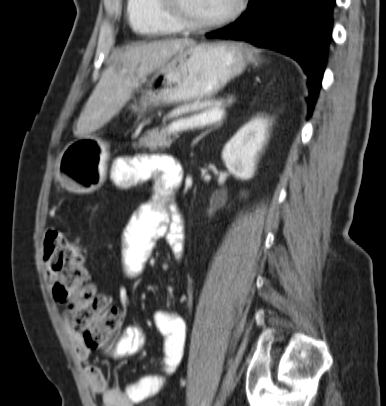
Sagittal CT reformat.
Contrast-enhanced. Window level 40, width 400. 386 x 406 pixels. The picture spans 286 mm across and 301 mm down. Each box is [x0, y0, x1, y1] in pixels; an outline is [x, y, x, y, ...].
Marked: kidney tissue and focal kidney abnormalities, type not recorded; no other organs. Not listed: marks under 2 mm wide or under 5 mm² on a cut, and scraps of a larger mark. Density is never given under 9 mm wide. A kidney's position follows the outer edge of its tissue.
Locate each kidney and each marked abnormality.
Left kidney [219, 113, 273, 182].
No focal abnormality is marked in the left kidney on this image.